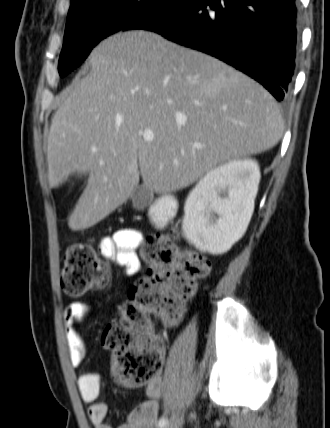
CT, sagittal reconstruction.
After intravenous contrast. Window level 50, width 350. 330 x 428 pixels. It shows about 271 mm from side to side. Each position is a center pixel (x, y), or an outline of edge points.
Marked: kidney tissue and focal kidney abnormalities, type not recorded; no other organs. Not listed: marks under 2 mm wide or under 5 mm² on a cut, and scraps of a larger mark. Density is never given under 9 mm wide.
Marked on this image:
Right kidney tissue: outline (237, 160) (254, 161) (257, 163) (260, 171) (260, 181) (255, 194) (254, 209) (251, 219) (246, 230) (229, 250) (220, 254) (213, 254) (206, 251) (202, 251) (190, 242) (183, 228) (183, 218) (187, 197) (193, 188) (210, 172) (222, 165).
The right kidney shows no marked focal lesion here.